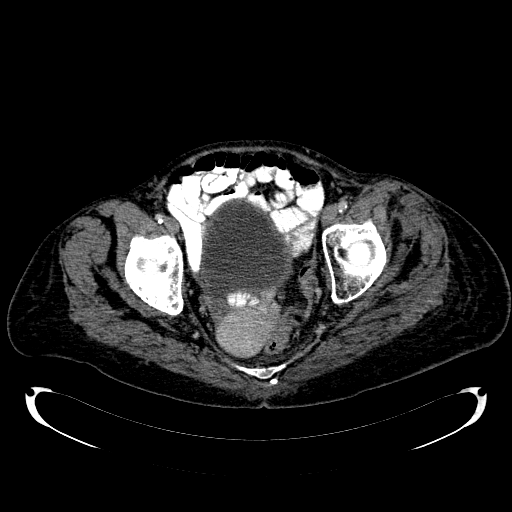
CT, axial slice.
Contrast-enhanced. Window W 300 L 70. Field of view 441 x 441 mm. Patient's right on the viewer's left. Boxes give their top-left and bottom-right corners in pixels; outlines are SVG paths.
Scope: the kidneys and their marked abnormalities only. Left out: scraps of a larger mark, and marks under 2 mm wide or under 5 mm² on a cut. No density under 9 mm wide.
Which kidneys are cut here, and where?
This slice is about 9 cm below the level of the kidneys and shows no kidney.
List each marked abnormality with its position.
None.